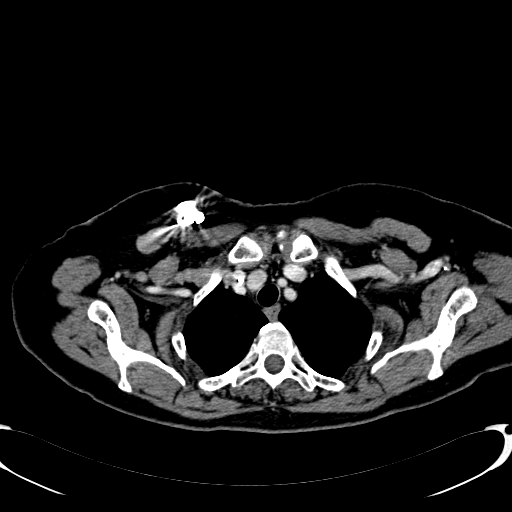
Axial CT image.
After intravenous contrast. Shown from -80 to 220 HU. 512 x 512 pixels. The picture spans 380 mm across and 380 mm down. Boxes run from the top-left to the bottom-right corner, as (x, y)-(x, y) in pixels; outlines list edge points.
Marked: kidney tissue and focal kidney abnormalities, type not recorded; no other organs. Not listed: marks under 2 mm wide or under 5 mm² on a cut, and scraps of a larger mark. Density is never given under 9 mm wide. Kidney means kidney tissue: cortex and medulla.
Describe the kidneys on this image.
No kidney is on this slice, which lies about 23 cm above the level of the kidneys.